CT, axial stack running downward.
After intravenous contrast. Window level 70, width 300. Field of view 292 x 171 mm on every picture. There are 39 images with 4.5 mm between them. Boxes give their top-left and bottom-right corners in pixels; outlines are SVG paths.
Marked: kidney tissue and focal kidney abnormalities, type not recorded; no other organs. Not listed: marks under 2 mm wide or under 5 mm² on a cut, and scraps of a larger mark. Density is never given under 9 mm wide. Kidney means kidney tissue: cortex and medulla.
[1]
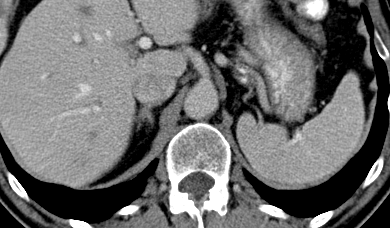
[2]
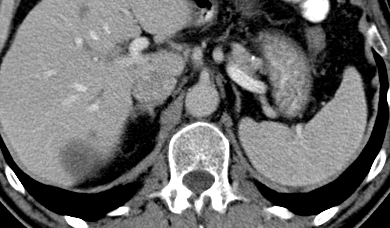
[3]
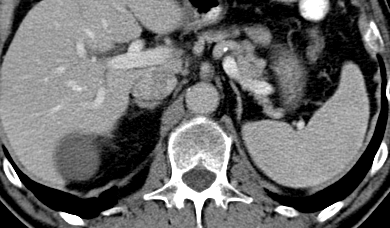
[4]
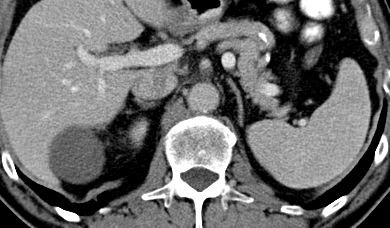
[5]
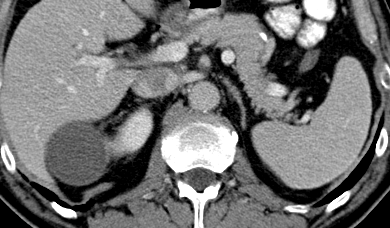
Right kidney: first seen on image 4. On image 5, right kidney x1=102 y1=106 x2=155 y2=160. The right kidney shows an abnormality that goes on past image 5.
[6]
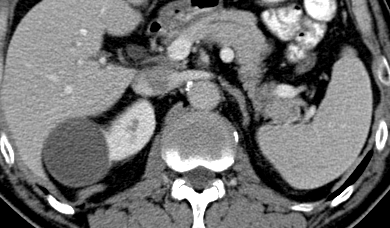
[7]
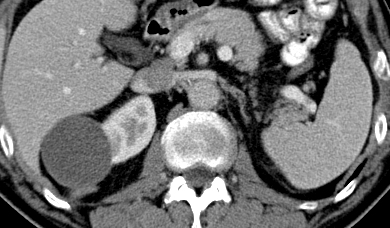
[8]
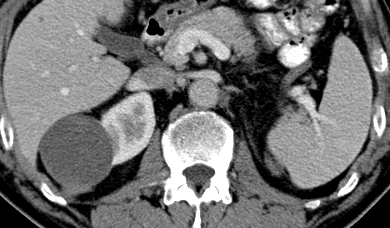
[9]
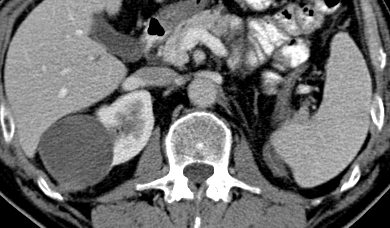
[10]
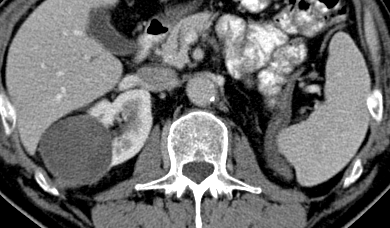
On image 10, right kidney outline M133 88L149 90L150 99L152 100V128L150 129L148 137L146 138L144 145L141 147V149L128 160L120 162L117 165L110 166L109 172L106 174L105 177H102L110 162L112 142L114 138L121 133L123 123L115 122L113 125L104 127L95 118L87 116V113L99 101L107 100L112 102L119 94L127 92L128 90Z. An abnormality on the right continues beyond image 10.
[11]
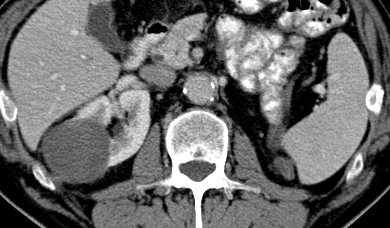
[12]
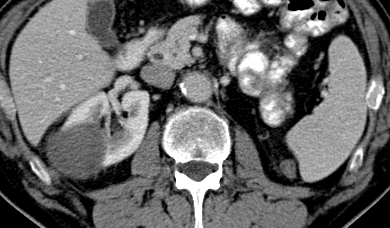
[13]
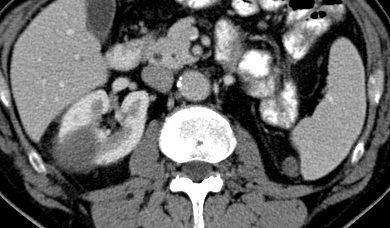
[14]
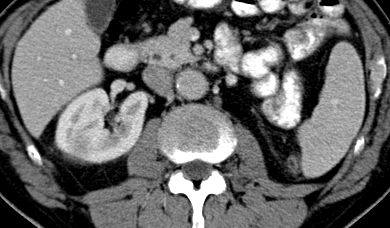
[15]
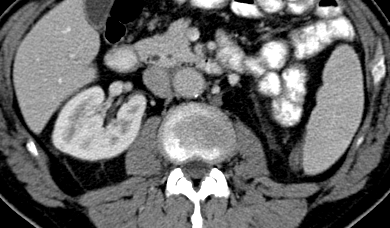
On image 12, right kidney outline M134 89L145 90L149 93L150 98L148 126L146 127L144 137L142 138L140 145L129 157L123 158L122 160L115 162L114 164H111L105 172L98 176H88L95 172L102 162L105 152V132H117L121 128V125L123 124L121 120H127L129 115L127 113L123 112L119 114L114 112L101 124L99 122L87 123L66 131L62 130L63 127L61 126L63 122L67 120L71 112L77 106L80 105L82 102L88 100L89 98L96 96L98 93H111L114 96H117V99L120 102L125 93Z. 59 x 55 mm abnormality of the right kidney, lateral upper third, seen from image 2 to 14; on image 9 it is at outline M69 113H76L84 116H94L98 118L99 121L109 131L112 132L115 137L114 146L112 149L113 157L111 164L104 176L93 184L68 185L62 183L54 178L47 171L41 159V156L36 149L42 133L59 118Z; average density 35 HU, lower than the kidney tissue beside it (about 140 HU).
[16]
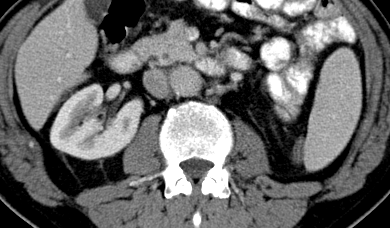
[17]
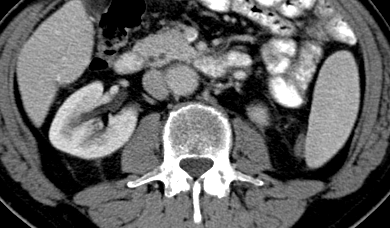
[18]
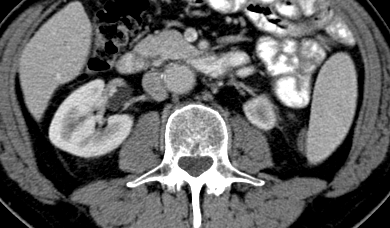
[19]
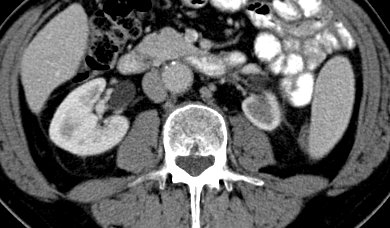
The left kidney comes into view on image 17. On image 18, right kidney x1=47 y1=78 x2=135 y2=159 and left kidney x1=242 y1=94 x2=279 y2=132. No abnormality is marked on images 16 to 19.
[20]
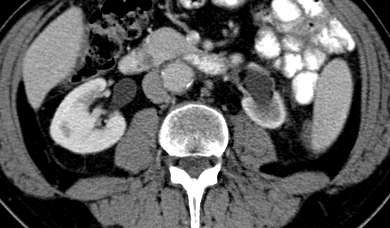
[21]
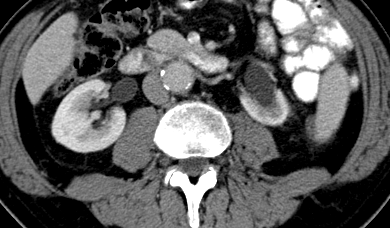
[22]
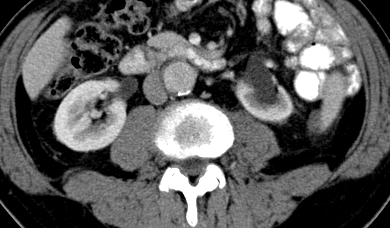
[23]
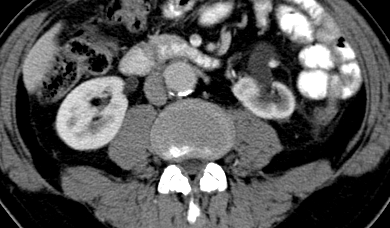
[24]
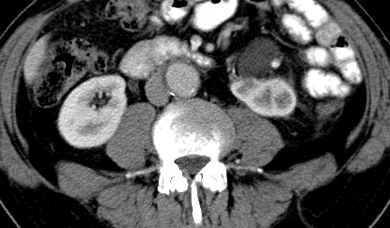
Image 20: right kidney x1=48 y1=76 x2=128 y2=156 and left kidney x1=239 y1=87 x2=288 y2=130. No abnormality is marked on images 20 to 24.
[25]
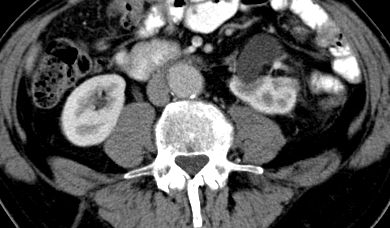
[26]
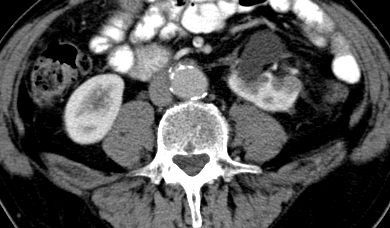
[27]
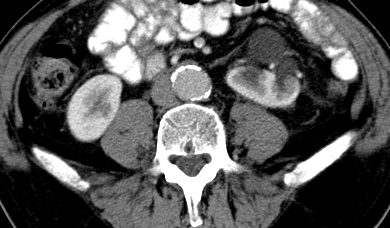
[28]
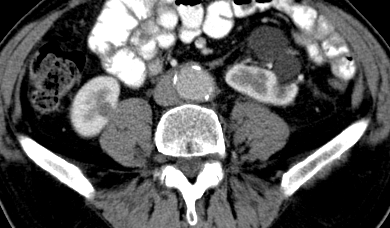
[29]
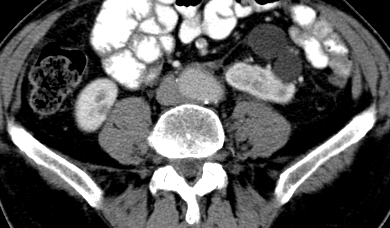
On image 28, right kidney outline M100 76H109L118 82V104L113 108L109 103H105L99 109V111L100 114L105 118H110L109 122L103 127V129L97 136L82 137L74 129L73 123L71 122V105L73 104L74 98L79 90L82 88V86H84L93 78Z and left kidney x1=224 y1=62 x2=300 y2=108. Abnormality of the right kidney, medial lower third, 12 x 11 mm, seen from image 27 to 29; on image 28 it is at x1=98 y1=102 x2=114 y2=119; about 55 HU inside, darker than the nearby kidney tissue (about 120 HU).
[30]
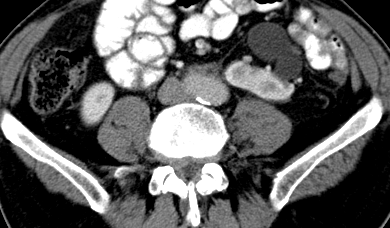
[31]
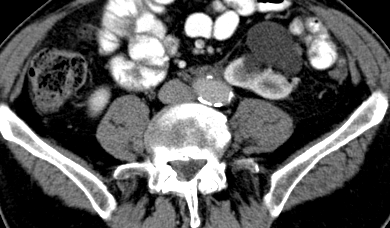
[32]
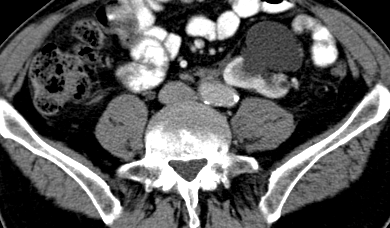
On image 30, right kidney x1=79 y1=80 x2=116 y2=127 and left kidney x1=221 y1=59 x2=296 y2=104. 6 x 5 mm abnormality of the left kidney, lateral part, at the junction of the lower third and middle third, on image 32 at x1=280 y1=80 x2=290 y2=89. The right kidney ends on image 31.
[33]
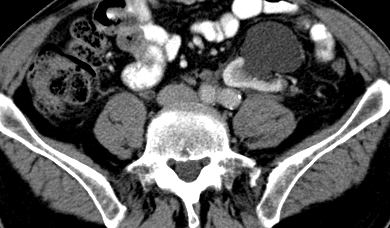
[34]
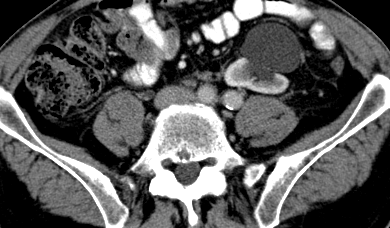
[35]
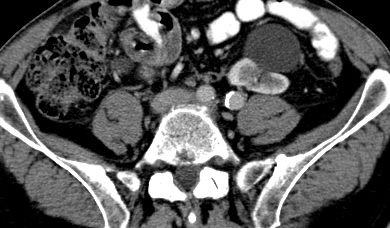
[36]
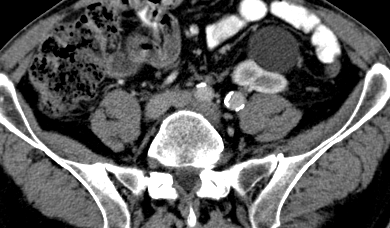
Image 33: left kidney x1=222 y1=55 x2=290 y2=96.
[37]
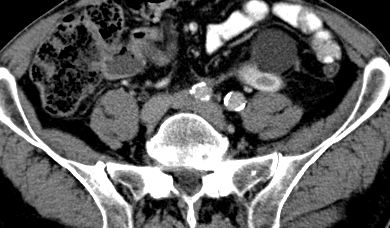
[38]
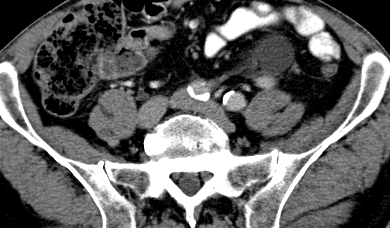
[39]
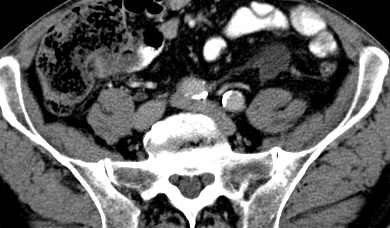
Image 38: left kidney x1=248 y1=71 x2=279 y2=92. No abnormality is marked on images 37 to 39. Left kidney: last seen on image 38.
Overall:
Right kidney: about 13.5 cm long, about 200 mL of kidney tissue, two marked abnormalities.
The left kidney measures about 10.5 cm from pole to pole (tissue volume about 70 mL), with one marked abnormality.